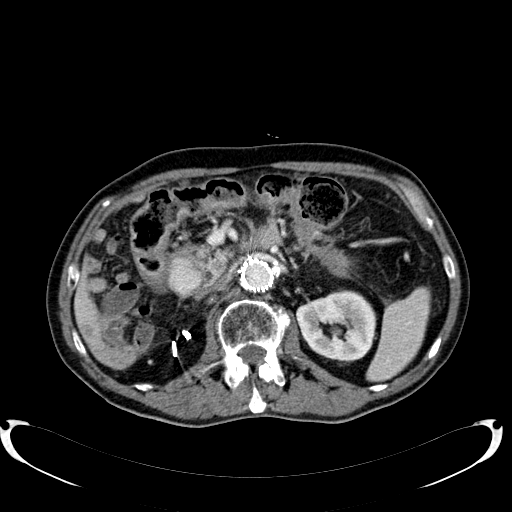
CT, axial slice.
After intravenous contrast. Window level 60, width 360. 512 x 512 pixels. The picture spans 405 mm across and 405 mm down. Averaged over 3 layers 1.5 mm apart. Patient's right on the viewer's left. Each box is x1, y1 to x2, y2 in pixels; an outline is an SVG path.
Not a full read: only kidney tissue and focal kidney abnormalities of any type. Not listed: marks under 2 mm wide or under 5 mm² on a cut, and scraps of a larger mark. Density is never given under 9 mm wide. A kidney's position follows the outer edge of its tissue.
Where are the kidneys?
There is no right kidney. Left kidney tissue: outline M338 292H354L362 296L372 307L375 316L374 338L372 346L363 358L352 360L351 362L326 358L323 355L316 353L303 338L300 326L298 325V321L296 318V312L298 308L301 306L306 305L308 302L324 298L330 295L331 293Z.
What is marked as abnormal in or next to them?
No focal abnormality is marked in the left kidney on this image.